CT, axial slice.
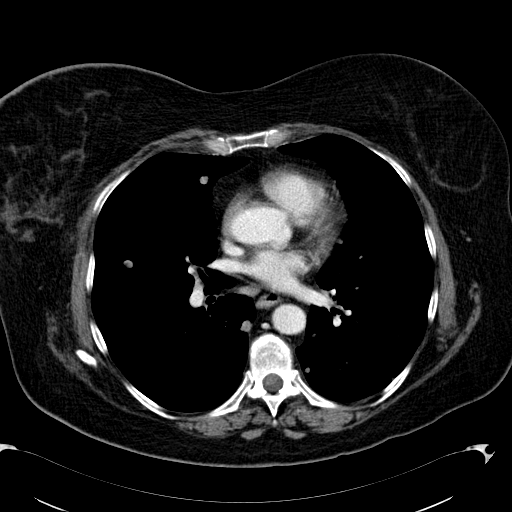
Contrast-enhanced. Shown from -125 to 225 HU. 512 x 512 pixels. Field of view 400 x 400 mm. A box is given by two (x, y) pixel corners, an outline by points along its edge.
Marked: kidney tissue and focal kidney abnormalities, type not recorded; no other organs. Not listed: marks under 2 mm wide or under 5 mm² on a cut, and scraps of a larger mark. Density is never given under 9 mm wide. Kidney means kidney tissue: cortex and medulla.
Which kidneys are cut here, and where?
The slice lies above the level of the kidneys, by roughly 10 cm; no kidney tissue is cut.
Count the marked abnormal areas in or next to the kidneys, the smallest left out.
None.